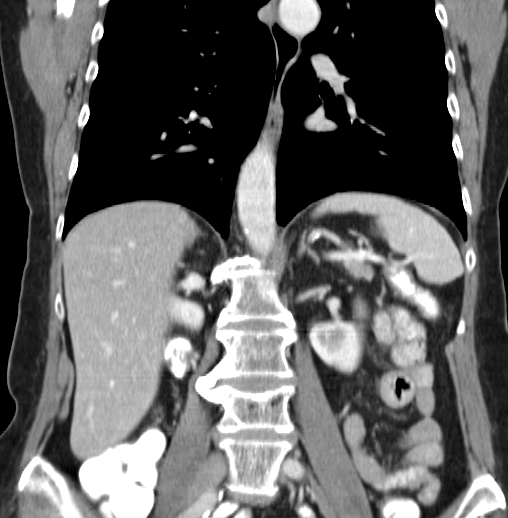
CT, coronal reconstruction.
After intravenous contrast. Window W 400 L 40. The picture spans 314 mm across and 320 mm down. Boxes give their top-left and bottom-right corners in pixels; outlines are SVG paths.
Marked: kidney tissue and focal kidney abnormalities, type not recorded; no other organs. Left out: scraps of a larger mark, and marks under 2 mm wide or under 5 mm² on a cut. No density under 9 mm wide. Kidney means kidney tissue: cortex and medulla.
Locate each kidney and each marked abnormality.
Right kidney tissue: x1=172 y1=299 x2=205 y2=332. Left kidney tissue: x1=307 y1=319 x2=364 y2=376.
No focal abnormality is recorded in either kidney on this cut.